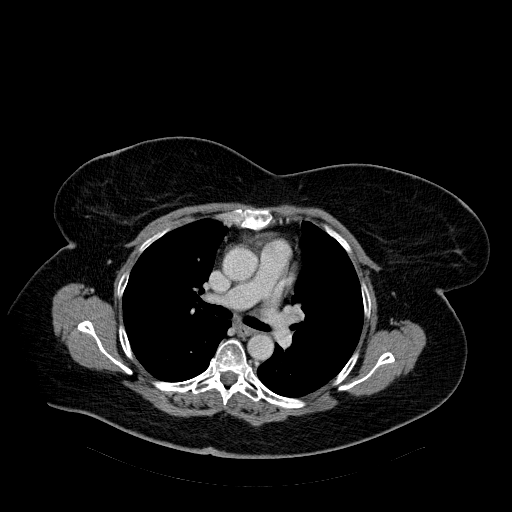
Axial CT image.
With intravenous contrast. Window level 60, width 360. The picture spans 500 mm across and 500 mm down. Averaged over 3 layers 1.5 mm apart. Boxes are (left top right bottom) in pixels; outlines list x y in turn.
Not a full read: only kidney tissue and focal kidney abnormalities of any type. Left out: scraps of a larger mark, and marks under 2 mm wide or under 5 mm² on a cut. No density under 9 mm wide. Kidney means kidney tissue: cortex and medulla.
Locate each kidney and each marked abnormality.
No kidney is on this slice, which lies about 16 cm above the level of the kidneys.